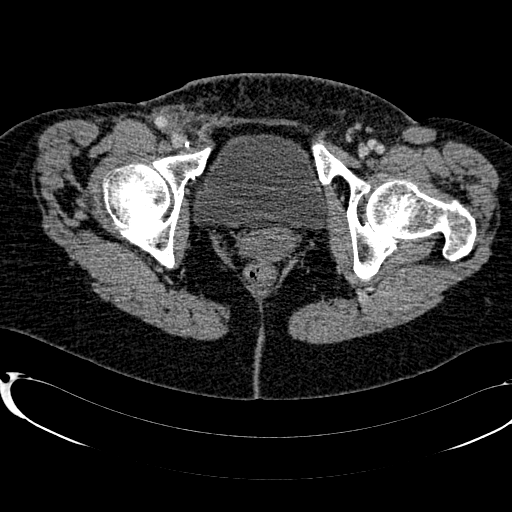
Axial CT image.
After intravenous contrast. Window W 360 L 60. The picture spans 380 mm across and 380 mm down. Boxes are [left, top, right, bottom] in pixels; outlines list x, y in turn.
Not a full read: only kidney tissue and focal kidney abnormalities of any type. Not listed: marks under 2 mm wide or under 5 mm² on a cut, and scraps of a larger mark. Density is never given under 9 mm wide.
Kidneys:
The slice lies below the level of the kidneys, by roughly 14 cm; no kidney tissue is cut.